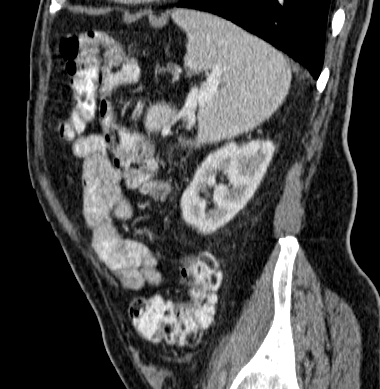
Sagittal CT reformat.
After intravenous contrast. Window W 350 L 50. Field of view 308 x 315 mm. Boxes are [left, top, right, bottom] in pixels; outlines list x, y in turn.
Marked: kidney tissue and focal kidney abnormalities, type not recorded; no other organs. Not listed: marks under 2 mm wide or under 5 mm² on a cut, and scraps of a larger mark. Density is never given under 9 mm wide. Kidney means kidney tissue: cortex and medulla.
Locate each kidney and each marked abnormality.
Left kidney tissue: [179, 139, 277, 237].
The left kidney shows no marked lesion here.